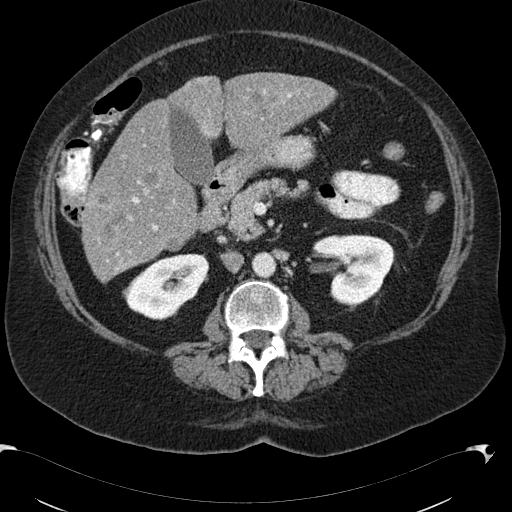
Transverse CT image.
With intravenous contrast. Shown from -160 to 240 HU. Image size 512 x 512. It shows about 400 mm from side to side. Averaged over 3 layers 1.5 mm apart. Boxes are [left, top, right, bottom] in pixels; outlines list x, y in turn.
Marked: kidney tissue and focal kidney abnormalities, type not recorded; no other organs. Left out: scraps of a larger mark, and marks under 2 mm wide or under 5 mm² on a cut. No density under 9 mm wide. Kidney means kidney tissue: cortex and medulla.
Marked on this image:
Right kidney tissue: [125, 252, 211, 321], at the level of its lower third. The left renal parenchyma is at [313, 234, 396, 307]; the slice crosses its middle third.
No focal lesion is recorded in either kidney on this cut.